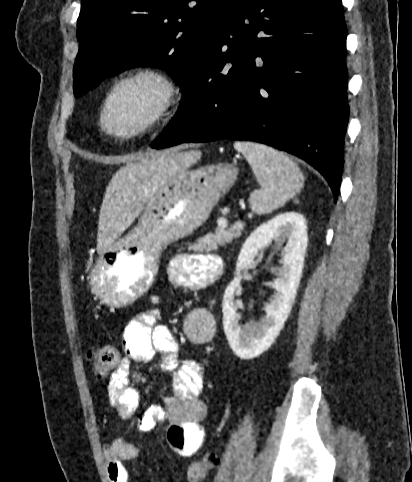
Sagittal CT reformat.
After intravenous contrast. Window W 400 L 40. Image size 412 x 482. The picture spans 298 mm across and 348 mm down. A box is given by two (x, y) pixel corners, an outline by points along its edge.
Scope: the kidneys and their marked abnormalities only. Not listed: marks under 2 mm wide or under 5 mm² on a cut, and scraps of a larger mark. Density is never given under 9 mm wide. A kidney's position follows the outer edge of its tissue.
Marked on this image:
Left kidney tissue: (220, 210)-(309, 362).
The left kidney shows no marked lesion here.